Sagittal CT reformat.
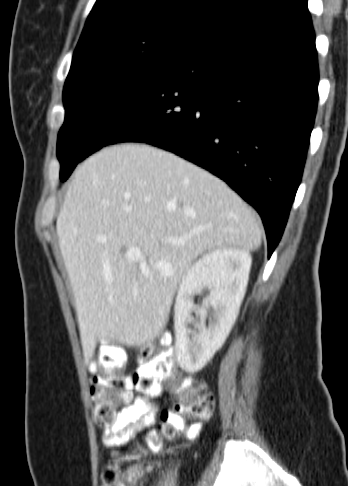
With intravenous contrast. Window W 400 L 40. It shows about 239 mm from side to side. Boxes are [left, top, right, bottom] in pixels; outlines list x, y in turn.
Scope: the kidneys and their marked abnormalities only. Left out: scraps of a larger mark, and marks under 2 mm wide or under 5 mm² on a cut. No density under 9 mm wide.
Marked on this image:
Right kidney [172, 247, 254, 376].
No abnormality is recorded in the right kidney on this cut.